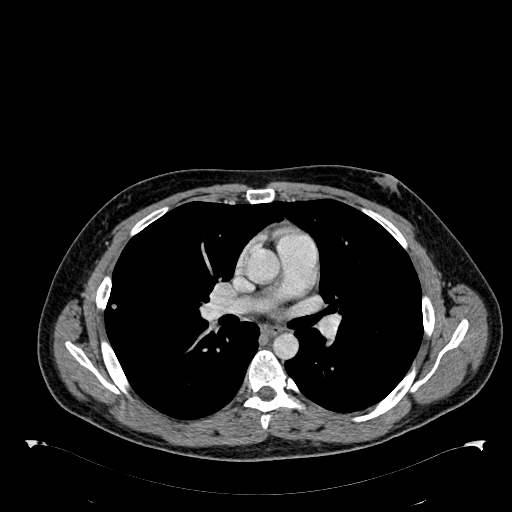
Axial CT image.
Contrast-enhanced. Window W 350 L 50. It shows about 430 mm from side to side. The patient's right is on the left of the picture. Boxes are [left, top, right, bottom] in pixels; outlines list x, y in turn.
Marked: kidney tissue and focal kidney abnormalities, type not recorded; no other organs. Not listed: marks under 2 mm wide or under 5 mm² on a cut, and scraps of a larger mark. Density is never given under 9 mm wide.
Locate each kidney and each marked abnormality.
The slice lies above the level of the kidneys, by roughly 15 cm; no kidney tissue is cut.